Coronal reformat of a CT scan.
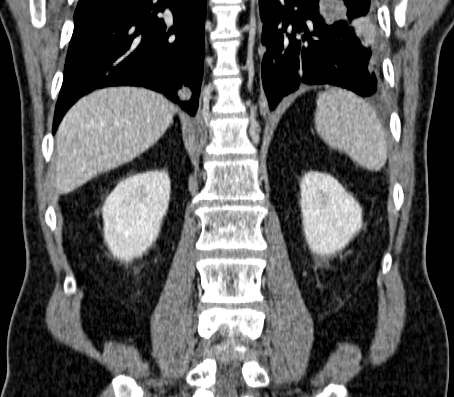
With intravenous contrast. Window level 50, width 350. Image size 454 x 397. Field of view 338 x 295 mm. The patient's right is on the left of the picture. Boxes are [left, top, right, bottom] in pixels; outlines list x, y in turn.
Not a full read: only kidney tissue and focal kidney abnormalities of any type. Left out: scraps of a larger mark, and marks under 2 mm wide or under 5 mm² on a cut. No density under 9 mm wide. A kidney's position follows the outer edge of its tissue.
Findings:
Right kidney [100, 169, 172, 266]. Left kidney [298, 169, 365, 256].
No focal abnormality is marked in either kidney on this image.